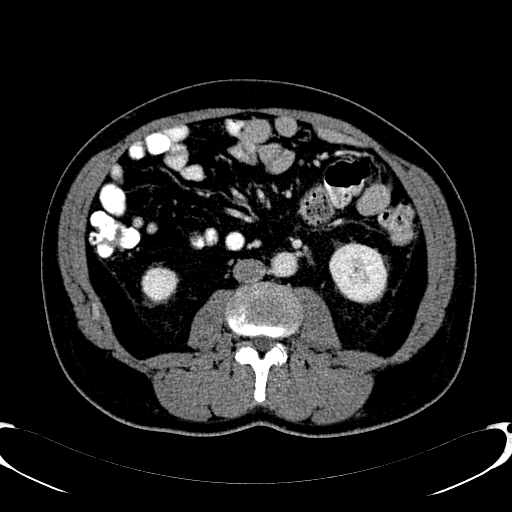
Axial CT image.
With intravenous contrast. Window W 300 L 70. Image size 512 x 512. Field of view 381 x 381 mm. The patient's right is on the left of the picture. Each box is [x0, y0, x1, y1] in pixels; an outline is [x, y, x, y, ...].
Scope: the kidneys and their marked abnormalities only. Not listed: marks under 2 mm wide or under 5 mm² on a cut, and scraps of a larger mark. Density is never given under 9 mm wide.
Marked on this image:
Right kidney tissue: [142, 265, 181, 303]; the slice crosses its lower pole. Left kidney [328, 241, 388, 304]; the slice crosses its lower pole.
No focal abnormality is marked in either kidney on this image.